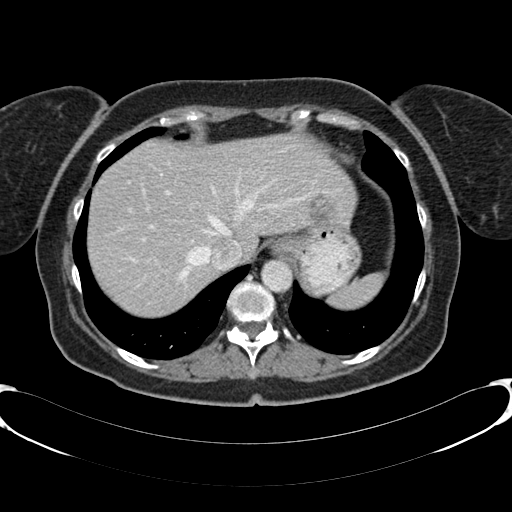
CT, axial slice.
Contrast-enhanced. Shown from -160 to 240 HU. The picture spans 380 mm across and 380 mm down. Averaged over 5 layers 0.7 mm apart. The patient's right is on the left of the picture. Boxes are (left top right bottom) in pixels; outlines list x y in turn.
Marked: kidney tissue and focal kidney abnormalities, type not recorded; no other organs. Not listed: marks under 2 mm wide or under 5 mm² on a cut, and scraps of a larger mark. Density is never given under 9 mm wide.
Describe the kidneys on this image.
No kidney is on this slice, which lies roughly 5 cm above the level of the kidney.